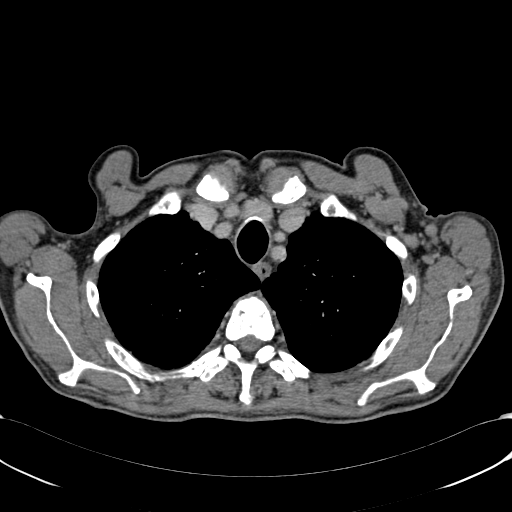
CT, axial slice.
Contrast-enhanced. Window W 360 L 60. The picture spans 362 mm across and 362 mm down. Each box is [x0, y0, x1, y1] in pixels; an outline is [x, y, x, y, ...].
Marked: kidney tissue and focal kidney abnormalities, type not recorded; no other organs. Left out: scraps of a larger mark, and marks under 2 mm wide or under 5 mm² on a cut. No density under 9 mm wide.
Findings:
This slice is about 25 cm above the level of the kidneys and shows no kidney.